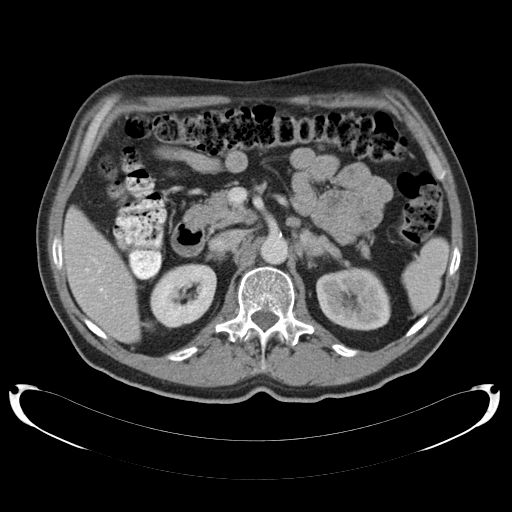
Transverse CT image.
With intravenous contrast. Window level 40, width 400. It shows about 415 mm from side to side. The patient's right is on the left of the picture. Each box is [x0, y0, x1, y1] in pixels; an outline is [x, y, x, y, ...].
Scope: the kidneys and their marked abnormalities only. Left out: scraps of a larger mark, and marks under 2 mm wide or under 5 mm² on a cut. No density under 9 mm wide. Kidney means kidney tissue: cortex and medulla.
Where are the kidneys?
Right kidney tissue: [149, 263, 219, 329]. Left kidney tissue: [314, 267, 392, 333], cut through its upper pole.
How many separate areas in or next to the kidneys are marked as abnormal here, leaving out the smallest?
None.
No focal abnormality is marked in either kidney on this image.